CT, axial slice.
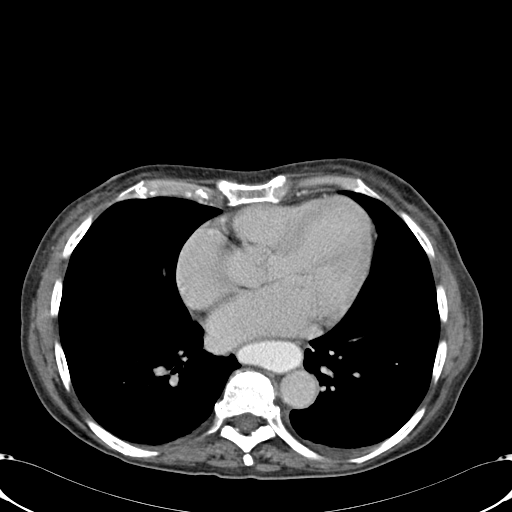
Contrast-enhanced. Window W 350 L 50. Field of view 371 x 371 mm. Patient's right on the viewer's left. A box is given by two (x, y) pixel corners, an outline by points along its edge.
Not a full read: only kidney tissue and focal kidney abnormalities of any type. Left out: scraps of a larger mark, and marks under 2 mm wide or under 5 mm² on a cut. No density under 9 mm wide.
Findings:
No kidney is on this slice, which lies about 14 cm above the level of the kidneys.